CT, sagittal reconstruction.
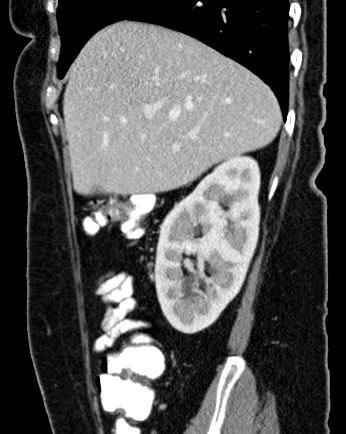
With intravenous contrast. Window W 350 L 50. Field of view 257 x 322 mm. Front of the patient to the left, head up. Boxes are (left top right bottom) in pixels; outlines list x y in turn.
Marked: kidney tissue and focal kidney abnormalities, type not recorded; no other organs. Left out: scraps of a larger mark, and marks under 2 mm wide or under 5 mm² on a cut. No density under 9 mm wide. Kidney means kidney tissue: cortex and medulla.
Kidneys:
Right kidney tissue: outline (236 156 249 156 254 158 257 161 262 173 259 193 261 217 259 226 259 239 247 270 246 280 241 291 209 327 195 334 182 333 173 328 165 318 156 296 155 262 161 225 163 220 174 206 181 199 192 192 197 185 219 164 226 159).
The right kidney shows no marked abnormality here.